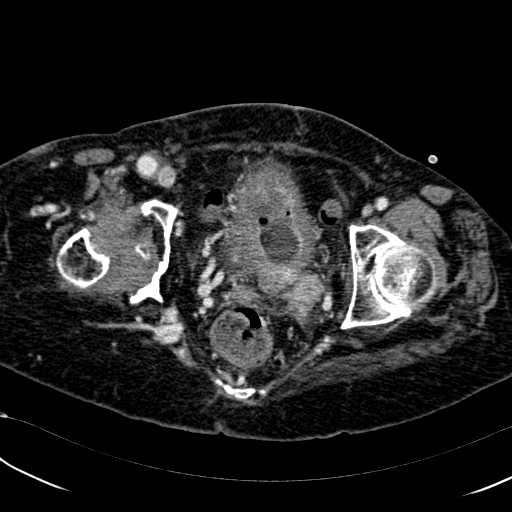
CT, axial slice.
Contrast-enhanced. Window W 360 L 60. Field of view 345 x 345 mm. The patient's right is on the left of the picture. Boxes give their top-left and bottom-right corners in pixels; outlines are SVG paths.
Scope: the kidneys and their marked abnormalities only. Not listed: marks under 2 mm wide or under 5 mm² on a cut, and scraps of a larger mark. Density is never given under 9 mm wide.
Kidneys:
This slice is about 17 cm below the level of the kidney and shows no kidney.